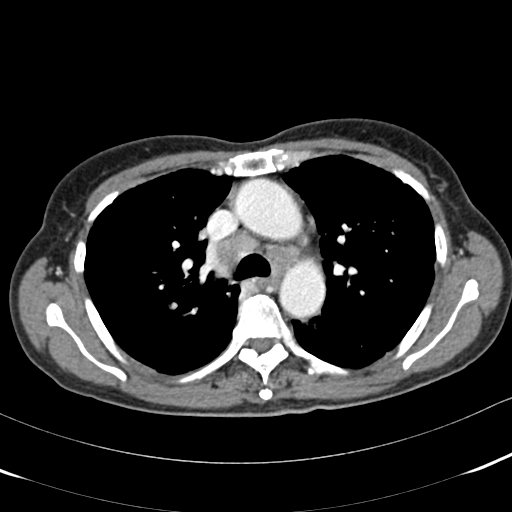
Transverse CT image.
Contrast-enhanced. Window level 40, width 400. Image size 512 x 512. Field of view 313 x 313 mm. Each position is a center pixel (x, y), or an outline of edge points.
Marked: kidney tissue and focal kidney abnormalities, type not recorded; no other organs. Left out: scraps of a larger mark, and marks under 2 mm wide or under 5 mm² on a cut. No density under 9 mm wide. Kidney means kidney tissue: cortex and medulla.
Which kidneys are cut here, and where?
No kidney is on this slice, which lies about 15 cm above the level of the kidneys.
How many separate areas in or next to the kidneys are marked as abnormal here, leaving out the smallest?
None.